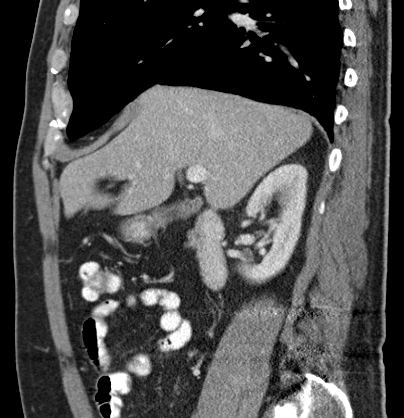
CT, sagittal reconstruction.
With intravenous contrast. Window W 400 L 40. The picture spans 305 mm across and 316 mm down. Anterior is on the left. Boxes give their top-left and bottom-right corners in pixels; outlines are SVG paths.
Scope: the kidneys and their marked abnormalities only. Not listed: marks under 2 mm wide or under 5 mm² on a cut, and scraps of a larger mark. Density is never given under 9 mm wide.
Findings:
Right kidney tissue: x1=240 y1=162 x2=310 y2=284.
No focal abnormality is marked in the right kidney on this image.